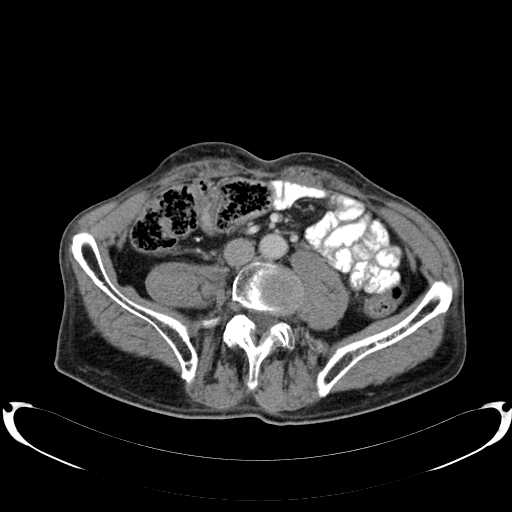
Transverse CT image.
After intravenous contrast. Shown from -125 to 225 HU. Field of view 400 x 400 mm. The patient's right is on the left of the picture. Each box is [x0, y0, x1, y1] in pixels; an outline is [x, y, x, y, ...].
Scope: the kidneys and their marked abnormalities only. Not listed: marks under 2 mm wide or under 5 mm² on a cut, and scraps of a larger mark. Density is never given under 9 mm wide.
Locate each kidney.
This slice is less than 3 cm below the level of the kidneys and shows no kidney.
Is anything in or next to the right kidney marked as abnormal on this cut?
No.
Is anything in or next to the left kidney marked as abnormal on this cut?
No.